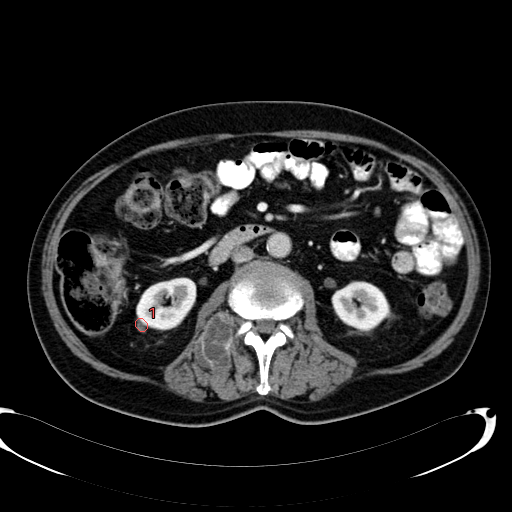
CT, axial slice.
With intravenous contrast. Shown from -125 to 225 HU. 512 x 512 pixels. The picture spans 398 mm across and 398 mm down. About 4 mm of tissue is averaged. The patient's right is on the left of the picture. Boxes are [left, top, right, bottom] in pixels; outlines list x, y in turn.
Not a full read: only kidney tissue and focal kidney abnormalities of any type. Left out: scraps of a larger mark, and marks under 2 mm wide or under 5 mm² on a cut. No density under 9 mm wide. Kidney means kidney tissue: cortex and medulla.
Right kidney tissue: outline [176, 278, 189, 278, 194, 282, 196, 287, 194, 305, 183, 321, 174, 328, 168, 330, 158, 330, 148, 327, 142, 320, 138, 318, 136, 313, 140, 298, 145, 291, 152, 285, 164, 281, 174, 280], at the level of its lower pole. Left kidney tissue: outline [353, 281, 362, 281, 377, 287, 387, 298, 389, 303, 389, 314, 380, 324, 374, 328, 368, 330, 359, 330, 354, 327, 351, 327, 345, 324, 335, 313, 332, 304, 332, 298, 334, 294, 338, 290, 344, 288]; the slice crosses its lower pole.
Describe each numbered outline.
1. Abnormality of the right kidney, posterolateral part, 0.9 x 0.7 cm.